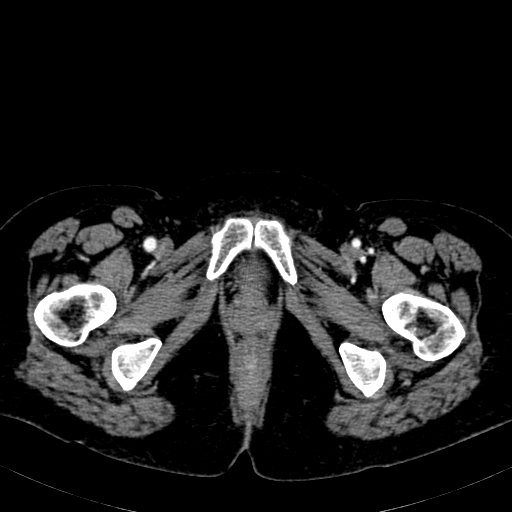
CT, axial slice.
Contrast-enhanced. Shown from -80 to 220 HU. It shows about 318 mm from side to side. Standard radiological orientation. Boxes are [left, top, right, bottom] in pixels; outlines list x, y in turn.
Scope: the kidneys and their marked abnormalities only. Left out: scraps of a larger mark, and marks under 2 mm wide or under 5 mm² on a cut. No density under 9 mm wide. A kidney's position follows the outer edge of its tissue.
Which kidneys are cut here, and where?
The slice lies below the level of the kidneys, by about 22 cm; no kidney tissue is cut.
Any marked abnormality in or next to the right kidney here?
No.
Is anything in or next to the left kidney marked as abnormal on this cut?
No.